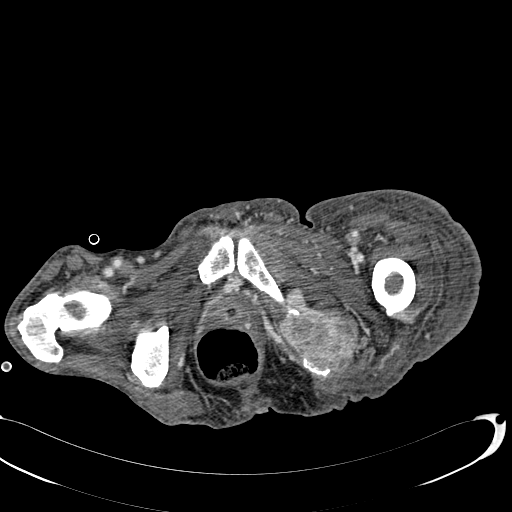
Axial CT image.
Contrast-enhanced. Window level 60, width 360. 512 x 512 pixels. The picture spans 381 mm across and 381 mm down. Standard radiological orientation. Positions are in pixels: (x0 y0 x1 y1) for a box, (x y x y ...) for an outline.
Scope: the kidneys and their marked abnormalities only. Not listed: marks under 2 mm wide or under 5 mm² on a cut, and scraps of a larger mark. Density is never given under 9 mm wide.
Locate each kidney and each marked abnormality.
No kidney is on this slice, which lies roughly 16 cm below the level of the kidney.